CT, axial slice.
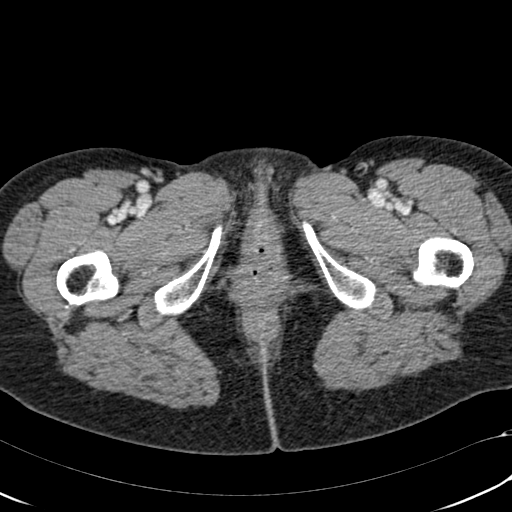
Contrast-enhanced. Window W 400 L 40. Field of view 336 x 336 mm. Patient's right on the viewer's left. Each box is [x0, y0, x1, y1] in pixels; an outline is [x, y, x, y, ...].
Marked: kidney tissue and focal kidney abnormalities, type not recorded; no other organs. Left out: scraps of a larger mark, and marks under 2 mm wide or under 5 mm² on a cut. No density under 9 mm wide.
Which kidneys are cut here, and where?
The slice lies below the level of the kidneys, by roughly 21 cm; no kidney tissue is cut.
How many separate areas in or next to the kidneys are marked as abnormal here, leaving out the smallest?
None.